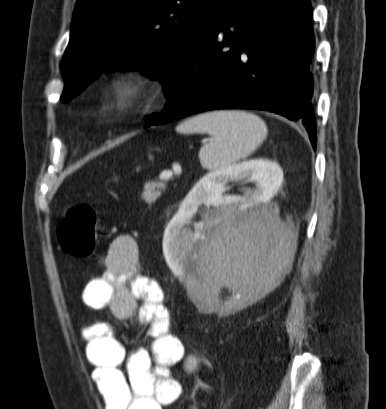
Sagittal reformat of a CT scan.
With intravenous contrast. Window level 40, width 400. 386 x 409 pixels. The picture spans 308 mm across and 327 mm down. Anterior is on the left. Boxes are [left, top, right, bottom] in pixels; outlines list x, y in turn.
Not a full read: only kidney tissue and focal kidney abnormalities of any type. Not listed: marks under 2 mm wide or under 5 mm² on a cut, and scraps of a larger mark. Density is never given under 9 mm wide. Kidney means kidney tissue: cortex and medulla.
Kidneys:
Left kidney tissue: outline [252, 159, 273, 160, 276, 161, 281, 167, 283, 171, 282, 184, 279, 193, 276, 195, 274, 201, 269, 203, 254, 204, 251, 206, 245, 206, 247, 202, 246, 201, 231, 201, 219, 205, 215, 208, 208, 208, 206, 210, 203, 210, 201, 211, 203, 212, 203, 216, 196, 216, 194, 219, 194, 222, 197, 223, 203, 219, 203, 222, 201, 223, 204, 224, 200, 230, 200, 232, 204, 238, 199, 240, 183, 242, 181, 244, 180, 246, 185, 252, 185, 257, 181, 257, 179, 259, 179, 260, 183, 263, 183, 274, 182, 276, 173, 276, 167, 265, 163, 252, 163, 237, 164, 231, 168, 223, 178, 210, 180, 204, 193, 186, 208, 173, 230, 167, 235, 163, 241, 163, 243, 161].
106 by 85 mm focal lesion of the left kidney, outline [230, 201, 247, 201, 242, 206, 243, 206, 250, 206, 253, 204, 265, 202, 275, 202, 274, 203, 279, 208, 279, 216, 282, 220, 291, 221, 295, 226, 297, 232, 297, 251, 289, 272, 269, 293, 253, 304, 248, 305, 242, 310, 235, 312, 233, 314, 219, 317, 217, 314, 201, 313, 199, 309, 192, 303, 192, 299, 184, 287, 175, 276, 181, 276, 183, 273, 181, 265, 183, 264, 179, 261, 179, 258, 183, 257, 185, 255, 185, 253, 180, 247, 181, 243, 205, 237, 200, 233, 200, 229, 204, 225, 201, 222, 204, 220, 204, 216, 201, 211, 207, 208, 214, 208, 218, 205]; attenuation near 55 HU, lower than the kidney tissue beside it (about 90 HU).